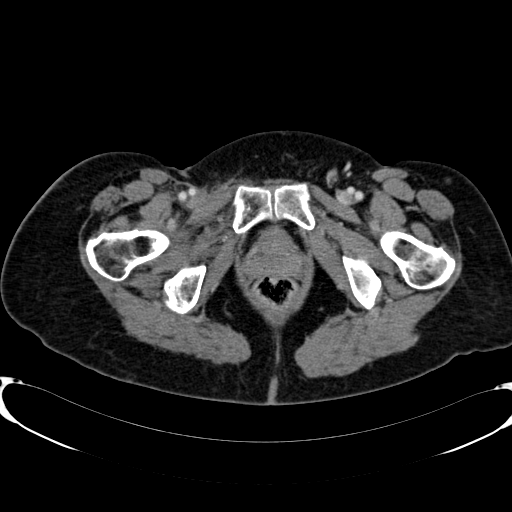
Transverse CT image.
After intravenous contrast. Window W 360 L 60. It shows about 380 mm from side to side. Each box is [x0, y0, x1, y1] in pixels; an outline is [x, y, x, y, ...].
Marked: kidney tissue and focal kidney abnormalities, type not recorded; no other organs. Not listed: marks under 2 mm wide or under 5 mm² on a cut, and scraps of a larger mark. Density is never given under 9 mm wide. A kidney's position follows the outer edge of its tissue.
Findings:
The slice lies below the level of the kidneys, by about 18 cm; no kidney tissue is cut.